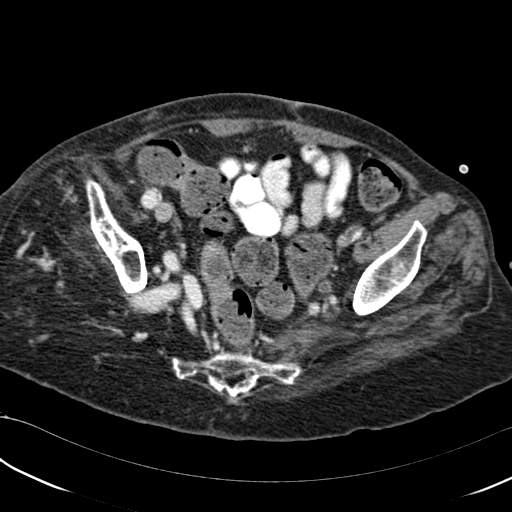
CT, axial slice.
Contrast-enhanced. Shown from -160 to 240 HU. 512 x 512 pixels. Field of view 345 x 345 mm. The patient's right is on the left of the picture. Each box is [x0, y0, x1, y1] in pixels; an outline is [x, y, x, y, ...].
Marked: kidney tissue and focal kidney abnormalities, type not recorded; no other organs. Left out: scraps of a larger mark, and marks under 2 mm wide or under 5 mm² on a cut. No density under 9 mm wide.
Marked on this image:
No kidney is on this slice, which lies about 13 cm below the level of the kidney.